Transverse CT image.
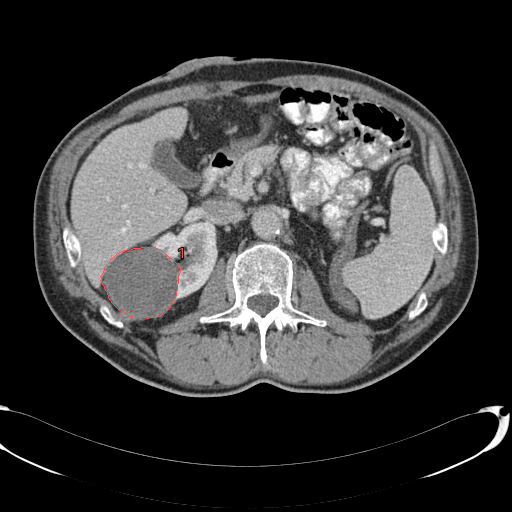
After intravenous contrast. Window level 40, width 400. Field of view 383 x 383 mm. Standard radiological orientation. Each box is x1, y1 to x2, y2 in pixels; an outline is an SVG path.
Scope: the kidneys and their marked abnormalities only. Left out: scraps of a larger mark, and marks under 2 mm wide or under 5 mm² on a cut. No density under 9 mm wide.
Right kidney tissue: in two parts, x1=113 y1=304 x2=150 y2=321 and outline M195 222L214 223L215 232L217 233V261L215 262L213 270L211 271L209 278L206 280V282L193 293L185 295L182 298L175 299L174 305L171 307L170 310H167L175 295L177 275L179 271L186 266L188 256L180 255L178 258L169 260L160 251L152 249V246L164 234L172 233L177 235L184 227L192 225Z, cut through its upper pole. No left kidney on this image.
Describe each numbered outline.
1. 58 by 51 mm abnormality of the right kidney, posterolateral part, attenuation near 35 HU, lower than the kidney tissue beside it (about 125 HU).